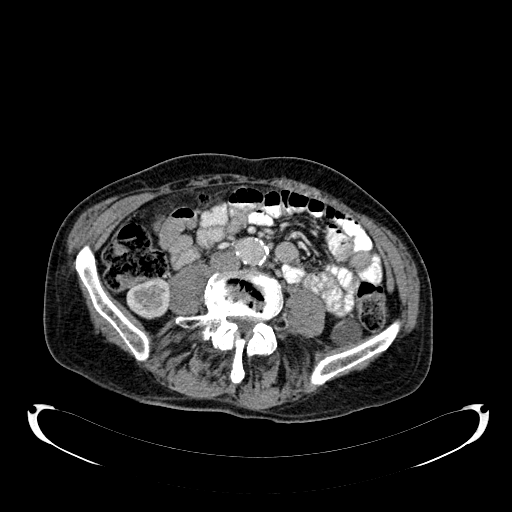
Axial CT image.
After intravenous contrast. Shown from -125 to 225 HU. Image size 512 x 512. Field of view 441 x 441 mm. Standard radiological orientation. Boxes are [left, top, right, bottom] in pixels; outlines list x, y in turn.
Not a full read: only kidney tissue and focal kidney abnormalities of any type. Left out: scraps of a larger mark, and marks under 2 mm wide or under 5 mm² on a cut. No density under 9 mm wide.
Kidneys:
Right kidney tissue: outline [156, 277, 168, 282, 168, 286, 170, 287, 171, 291, 170, 308, 163, 316, 153, 319, 144, 318, 139, 316, 137, 313, 130, 309, 127, 303, 127, 293, 136, 284, 142, 283, 147, 280, 155, 279], cut through its lower pole. No left kidney tissue is outlined on this cut, only the abnormality.
Abnormality of the left kidney, 28 x 22 mm, at [329, 318, 363, 347]; mean about 10 HU, close to water in density.